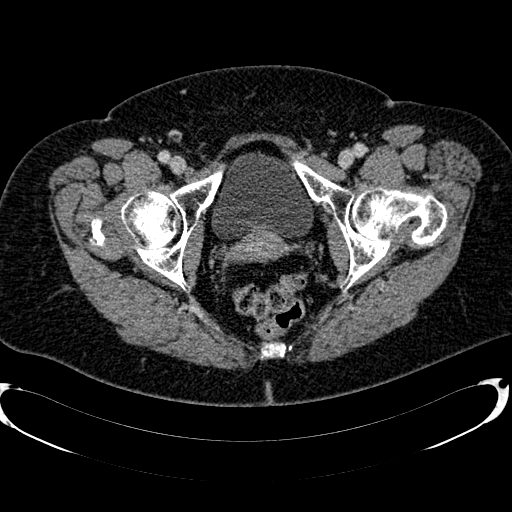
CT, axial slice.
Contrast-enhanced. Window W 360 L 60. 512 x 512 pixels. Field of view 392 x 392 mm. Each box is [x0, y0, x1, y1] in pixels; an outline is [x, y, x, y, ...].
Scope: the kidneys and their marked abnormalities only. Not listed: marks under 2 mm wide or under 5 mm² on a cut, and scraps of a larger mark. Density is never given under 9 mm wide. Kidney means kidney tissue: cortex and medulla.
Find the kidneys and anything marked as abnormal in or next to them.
The slice lies below the level of the kidneys, by roughly 16 cm; no kidney tissue is cut.